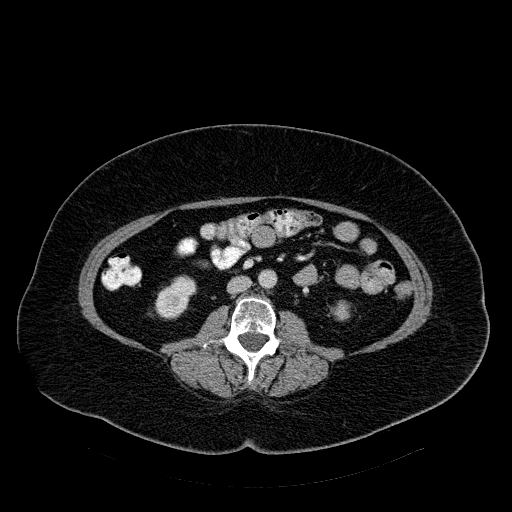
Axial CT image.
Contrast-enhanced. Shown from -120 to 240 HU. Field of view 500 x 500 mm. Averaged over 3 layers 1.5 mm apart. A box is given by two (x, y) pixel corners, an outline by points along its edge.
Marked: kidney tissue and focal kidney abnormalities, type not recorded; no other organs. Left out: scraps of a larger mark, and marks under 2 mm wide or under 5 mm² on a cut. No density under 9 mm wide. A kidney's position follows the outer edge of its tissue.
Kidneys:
Right kidney tissue: outline (178, 278) (187, 278) (191, 280) (195, 285) (195, 291) (189, 297) (186, 307) (181, 313) (174, 317) (164, 317) (157, 311) (157, 300) (159, 294) (168, 287) (170, 287) (174, 281), cut through its lower pole. Left kidney tissue: outline (339, 303) (343, 303) (347, 305) (349, 311) (349, 317) (347, 319) (339, 319) (334, 314) (334, 311), at the level of its lower pole.
No lesion is recorded in either kidney on this cut.